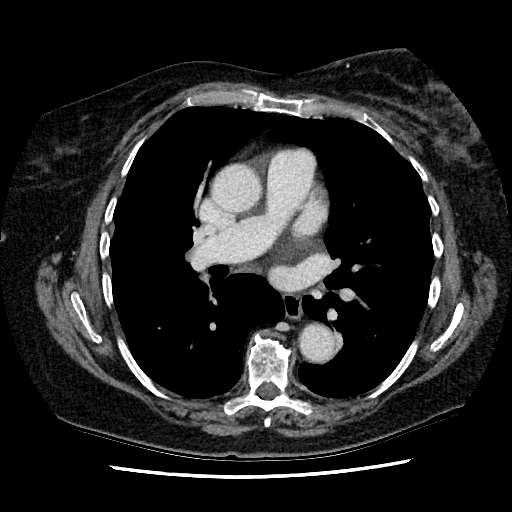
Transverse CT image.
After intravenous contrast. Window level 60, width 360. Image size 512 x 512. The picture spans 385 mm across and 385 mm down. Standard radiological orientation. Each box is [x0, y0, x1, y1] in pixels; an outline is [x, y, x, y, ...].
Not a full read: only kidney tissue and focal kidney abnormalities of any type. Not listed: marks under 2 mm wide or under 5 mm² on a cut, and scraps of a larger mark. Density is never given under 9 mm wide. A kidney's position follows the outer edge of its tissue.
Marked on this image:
The slice lies above the level of the kidneys, by roughly 8 cm; no kidney tissue is cut.